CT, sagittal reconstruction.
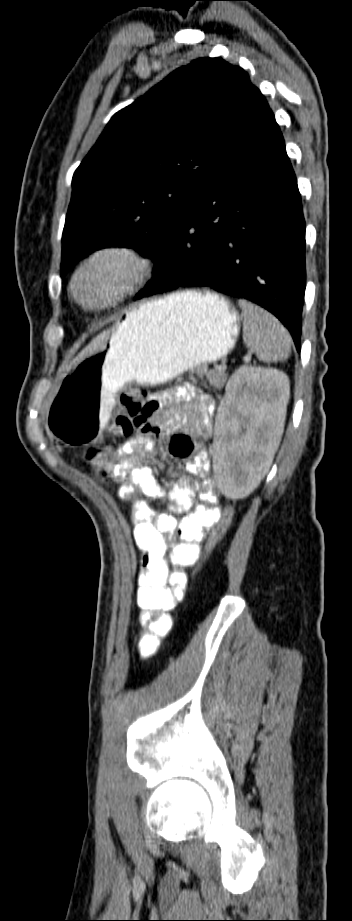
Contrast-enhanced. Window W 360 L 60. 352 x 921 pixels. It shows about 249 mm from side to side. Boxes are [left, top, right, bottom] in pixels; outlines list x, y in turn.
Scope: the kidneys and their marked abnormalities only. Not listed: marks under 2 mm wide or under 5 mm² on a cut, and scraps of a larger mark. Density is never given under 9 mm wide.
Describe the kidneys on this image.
Left kidney [211, 365, 292, 503].
No focal lesion is recorded in the left kidney on this cut.